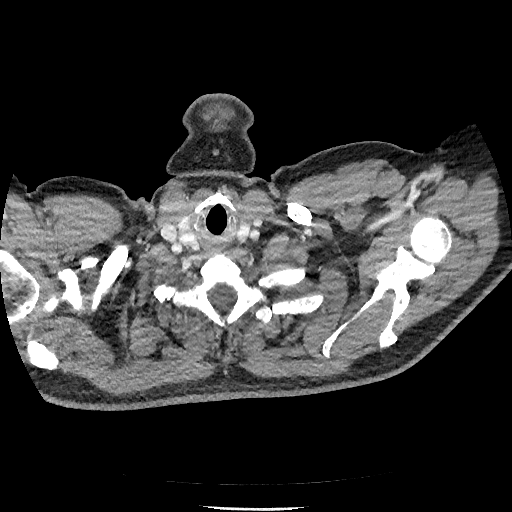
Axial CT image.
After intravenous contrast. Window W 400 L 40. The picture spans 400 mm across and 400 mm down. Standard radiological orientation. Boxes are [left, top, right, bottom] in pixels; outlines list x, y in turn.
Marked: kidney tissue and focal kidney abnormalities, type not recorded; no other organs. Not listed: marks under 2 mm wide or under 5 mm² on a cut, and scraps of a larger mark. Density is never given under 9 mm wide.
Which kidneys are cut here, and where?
The slice lies above the level of the kidney, by roughly 24 cm; no kidney tissue is cut.
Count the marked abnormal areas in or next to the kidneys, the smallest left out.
None.